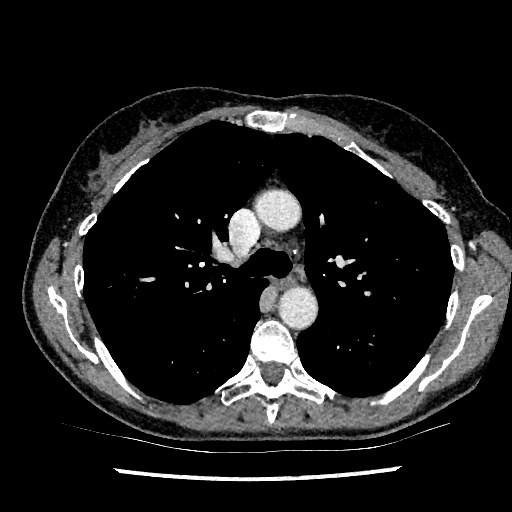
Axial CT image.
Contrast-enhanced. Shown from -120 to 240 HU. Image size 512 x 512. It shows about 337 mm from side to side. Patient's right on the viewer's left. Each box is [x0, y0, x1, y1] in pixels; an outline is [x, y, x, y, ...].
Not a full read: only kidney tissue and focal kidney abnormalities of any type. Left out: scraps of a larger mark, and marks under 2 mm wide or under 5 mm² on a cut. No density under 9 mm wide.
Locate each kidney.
No kidney is on this slice, which lies about 18 cm above the level of the kidneys.
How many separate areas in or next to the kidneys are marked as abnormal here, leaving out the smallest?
None.